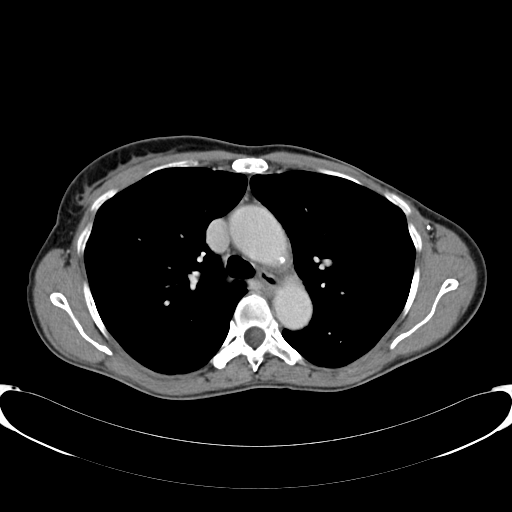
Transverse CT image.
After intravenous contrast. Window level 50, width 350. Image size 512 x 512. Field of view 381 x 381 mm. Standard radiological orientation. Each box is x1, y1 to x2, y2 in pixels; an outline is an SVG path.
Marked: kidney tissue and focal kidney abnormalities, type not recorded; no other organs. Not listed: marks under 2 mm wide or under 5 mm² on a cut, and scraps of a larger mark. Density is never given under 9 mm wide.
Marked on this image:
No kidney is on this slice, which lies about 16 cm above the level of the kidneys.